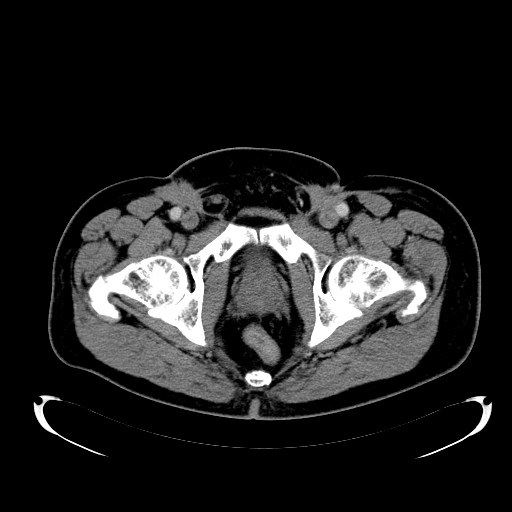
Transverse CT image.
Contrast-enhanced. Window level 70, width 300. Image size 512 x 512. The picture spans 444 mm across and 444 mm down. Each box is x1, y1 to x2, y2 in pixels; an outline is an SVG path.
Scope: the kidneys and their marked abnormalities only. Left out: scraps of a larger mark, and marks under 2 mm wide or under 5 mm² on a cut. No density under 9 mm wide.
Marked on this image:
This slice is about 18 cm below the level of the kidneys and shows no kidney.